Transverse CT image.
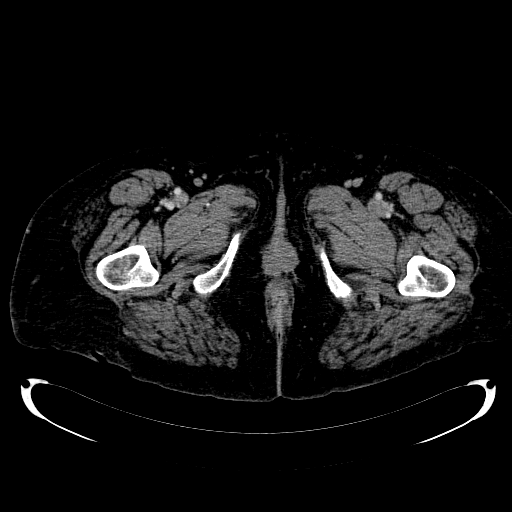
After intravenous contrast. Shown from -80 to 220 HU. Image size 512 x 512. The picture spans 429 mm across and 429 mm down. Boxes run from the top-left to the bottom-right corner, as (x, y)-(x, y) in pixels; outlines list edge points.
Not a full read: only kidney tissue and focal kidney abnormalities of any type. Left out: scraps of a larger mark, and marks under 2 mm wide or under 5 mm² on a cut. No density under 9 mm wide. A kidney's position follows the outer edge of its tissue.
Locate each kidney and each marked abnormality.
No kidney is on this slice, which lies roughly 23 cm below the level of the kidney.